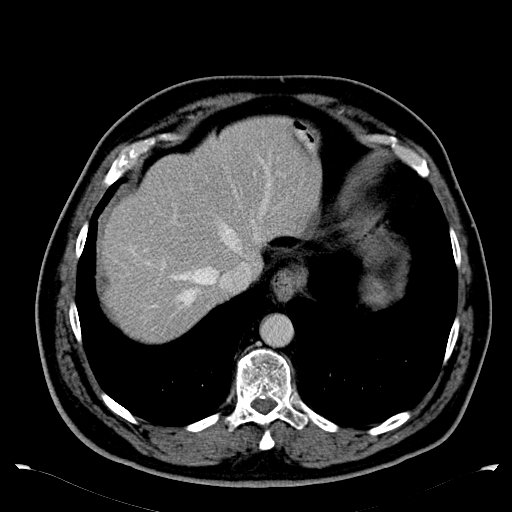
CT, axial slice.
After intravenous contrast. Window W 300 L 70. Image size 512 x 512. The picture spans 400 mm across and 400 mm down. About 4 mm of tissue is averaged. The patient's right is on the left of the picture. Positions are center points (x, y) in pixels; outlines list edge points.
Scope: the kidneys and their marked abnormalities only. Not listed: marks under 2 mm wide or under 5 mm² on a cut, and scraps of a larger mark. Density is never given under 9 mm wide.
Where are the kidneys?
This slice is roughly 3 cm above the level of the kidneys and shows no kidney.
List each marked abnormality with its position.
None.